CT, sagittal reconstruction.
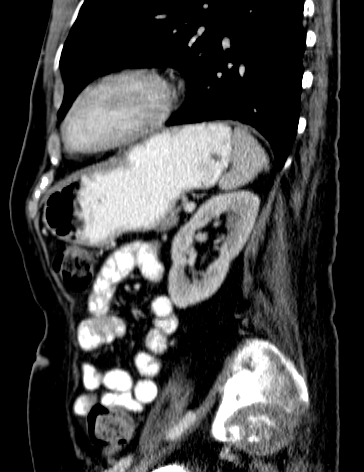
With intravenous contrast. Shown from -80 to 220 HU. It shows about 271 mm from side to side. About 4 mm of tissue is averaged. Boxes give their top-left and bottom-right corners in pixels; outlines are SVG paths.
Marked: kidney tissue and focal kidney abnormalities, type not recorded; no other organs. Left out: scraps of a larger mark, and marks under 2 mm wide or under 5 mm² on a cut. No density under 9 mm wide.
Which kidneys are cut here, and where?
Left kidney x1=166 y1=189 x2=262 y2=310.
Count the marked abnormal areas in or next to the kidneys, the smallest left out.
None.
No focal abnormality is recorded in the left kidney on this cut.